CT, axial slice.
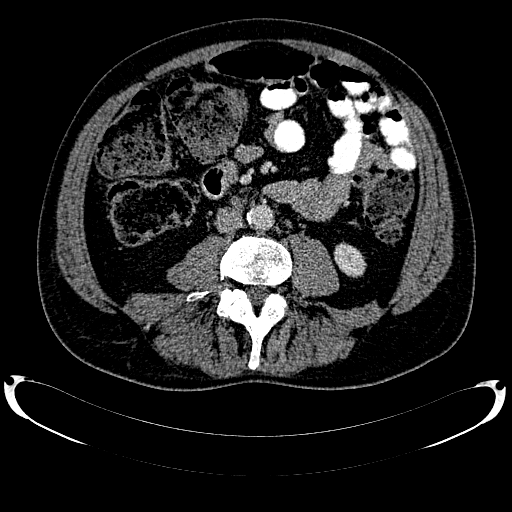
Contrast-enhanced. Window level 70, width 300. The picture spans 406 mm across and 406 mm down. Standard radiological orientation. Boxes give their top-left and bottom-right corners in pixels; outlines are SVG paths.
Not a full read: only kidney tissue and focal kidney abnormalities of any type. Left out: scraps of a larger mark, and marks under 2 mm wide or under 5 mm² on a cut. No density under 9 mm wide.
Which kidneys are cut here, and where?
This cut lies at the very end of the right kidney. Left kidney x1=332 y1=242 x2=367 y2=279, at the level of its lower pole.
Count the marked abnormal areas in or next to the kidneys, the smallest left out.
None.
The left kidney shows no marked lesion here.